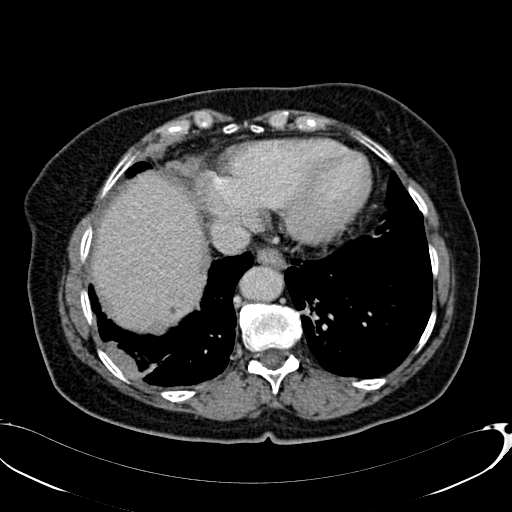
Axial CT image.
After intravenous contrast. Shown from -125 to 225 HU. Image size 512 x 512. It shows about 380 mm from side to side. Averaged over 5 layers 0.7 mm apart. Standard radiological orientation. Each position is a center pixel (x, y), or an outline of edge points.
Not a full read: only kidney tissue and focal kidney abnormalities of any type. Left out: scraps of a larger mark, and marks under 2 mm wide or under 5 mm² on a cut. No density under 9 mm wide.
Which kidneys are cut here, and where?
The slice lies above the level of the kidneys, by about 6 cm; no kidney tissue is cut.
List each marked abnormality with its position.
None.